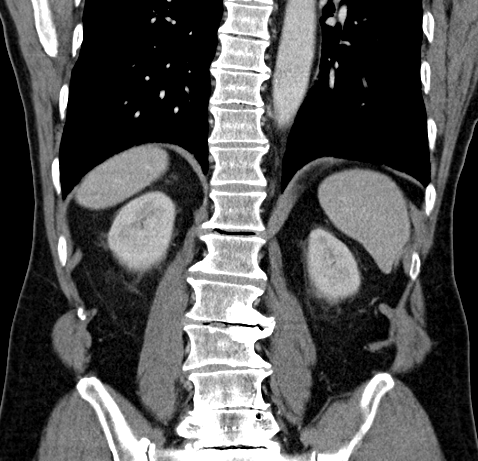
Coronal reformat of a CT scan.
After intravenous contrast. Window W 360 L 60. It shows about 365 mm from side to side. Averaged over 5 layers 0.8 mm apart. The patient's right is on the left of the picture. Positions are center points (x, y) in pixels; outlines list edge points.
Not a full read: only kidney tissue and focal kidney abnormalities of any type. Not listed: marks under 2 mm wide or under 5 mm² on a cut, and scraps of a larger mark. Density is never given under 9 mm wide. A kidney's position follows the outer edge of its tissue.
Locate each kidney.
Right kidney tissue: outline (151, 190) (160, 190) (172, 200) (175, 206) (175, 219) (171, 239) (163, 257) (155, 265) (146, 271) (140, 272) (129, 268) (123, 262) (120, 261) (109, 246) (108, 234) (112, 227) (114, 219) (116, 218) (120, 210) (134, 198). Left kidney tissue: outline (317, 227) (327, 229) (332, 233) (345, 244) (354, 256) (358, 265) (361, 280) (359, 289) (354, 295) (335, 300) (321, 295) (313, 286) (308, 272) (307, 253) (308, 239) (310, 233) (312, 229).
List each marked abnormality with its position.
No abnormality is recorded in either kidney on this cut.